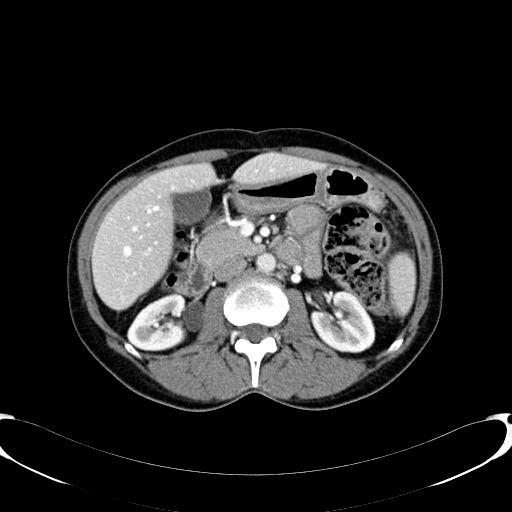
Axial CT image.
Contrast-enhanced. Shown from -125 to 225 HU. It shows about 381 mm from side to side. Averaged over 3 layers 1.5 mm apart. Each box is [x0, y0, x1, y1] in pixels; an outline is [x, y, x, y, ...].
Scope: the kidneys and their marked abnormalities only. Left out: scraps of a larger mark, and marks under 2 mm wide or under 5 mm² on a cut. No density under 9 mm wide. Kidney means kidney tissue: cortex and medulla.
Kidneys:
Right kidney tissue: outline [172, 294, 179, 295, 183, 298, 183, 313, 180, 317, 173, 316, 172, 314, 169, 313, 167, 316, 161, 319, 159, 323, 161, 325, 167, 323, 180, 325, 181, 327, 183, 327, 185, 331, 184, 340, 175, 347, 165, 349, 164, 351, 144, 351, 143, 349, 133, 347, 130, 344, 129, 339, 127, 339, 127, 332, 138, 314, 146, 306, 160, 300, 161, 298, 171, 296]. Left kidney tissue: outline [337, 292, 353, 294, 357, 297, 357, 299, 363, 305, 363, 307, 366, 309, 368, 315, 371, 318, 372, 324, 374, 325, 375, 331, 374, 343, 370, 348, 365, 349, 361, 352, 337, 351, 336, 349, 329, 347, 317, 335, 312, 323, 313, 312, 323, 312, 325, 317, 326, 314, 329, 317, 331, 317, 332, 322, 336, 325, 339, 322, 339, 319, 347, 316, 346, 314, 343, 314, 343, 312, 340, 309, 336, 309, 336, 307, 333, 305, 332, 294], at the level of its interpolar region.
No abnormality is recorded in either kidney on this cut.